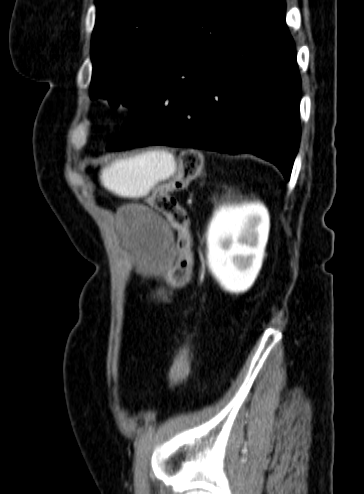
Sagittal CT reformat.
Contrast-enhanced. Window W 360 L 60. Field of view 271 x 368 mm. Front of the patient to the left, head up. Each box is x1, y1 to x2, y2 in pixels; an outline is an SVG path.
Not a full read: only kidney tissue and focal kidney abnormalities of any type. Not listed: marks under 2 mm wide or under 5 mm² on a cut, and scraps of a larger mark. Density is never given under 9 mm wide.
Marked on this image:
Left kidney x1=205 y1=199 x2=272 y2=295.
The left kidney shows no marked focal lesion here.